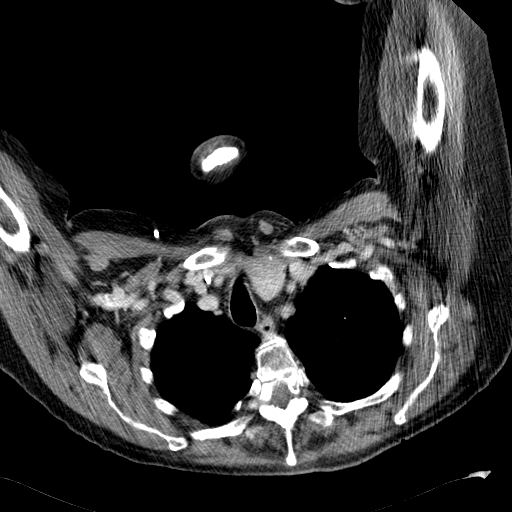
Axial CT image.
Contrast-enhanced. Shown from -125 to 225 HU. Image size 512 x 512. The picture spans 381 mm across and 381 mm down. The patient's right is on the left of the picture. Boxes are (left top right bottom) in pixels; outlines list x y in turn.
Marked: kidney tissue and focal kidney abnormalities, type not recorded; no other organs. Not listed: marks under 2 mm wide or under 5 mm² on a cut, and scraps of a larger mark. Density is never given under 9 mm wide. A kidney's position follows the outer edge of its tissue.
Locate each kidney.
No kidney is on this slice, which lies about 18 cm above the level of the kidneys.
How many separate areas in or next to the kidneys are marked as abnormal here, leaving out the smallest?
None.